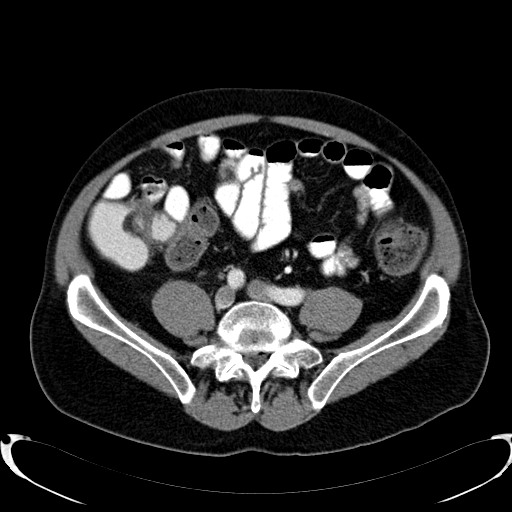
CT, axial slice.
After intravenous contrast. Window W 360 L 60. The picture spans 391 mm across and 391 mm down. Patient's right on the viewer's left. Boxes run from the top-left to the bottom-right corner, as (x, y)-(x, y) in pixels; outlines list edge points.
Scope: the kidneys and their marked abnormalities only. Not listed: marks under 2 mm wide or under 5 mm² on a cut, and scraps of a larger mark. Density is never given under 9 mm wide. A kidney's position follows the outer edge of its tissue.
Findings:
This slice is roughly 4 cm below the level of the kidney and shows no kidney.